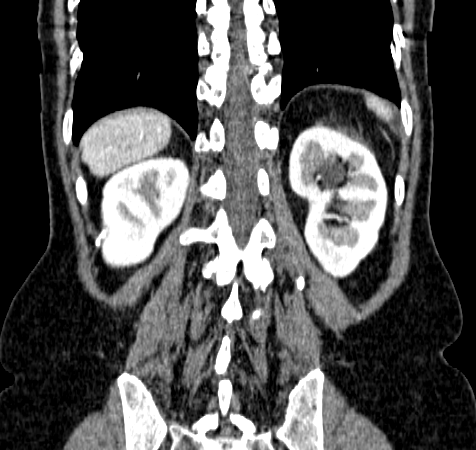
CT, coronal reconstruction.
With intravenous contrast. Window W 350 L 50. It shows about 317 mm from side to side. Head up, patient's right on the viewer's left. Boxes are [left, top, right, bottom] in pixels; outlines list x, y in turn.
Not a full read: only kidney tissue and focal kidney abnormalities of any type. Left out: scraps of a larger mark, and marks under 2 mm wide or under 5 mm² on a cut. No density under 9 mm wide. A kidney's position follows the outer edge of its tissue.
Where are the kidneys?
Right kidney [102, 156, 189, 268]. Left kidney tissue: [287, 124, 389, 279].
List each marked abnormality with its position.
No focal lesion is recorded in either kidney on this cut.